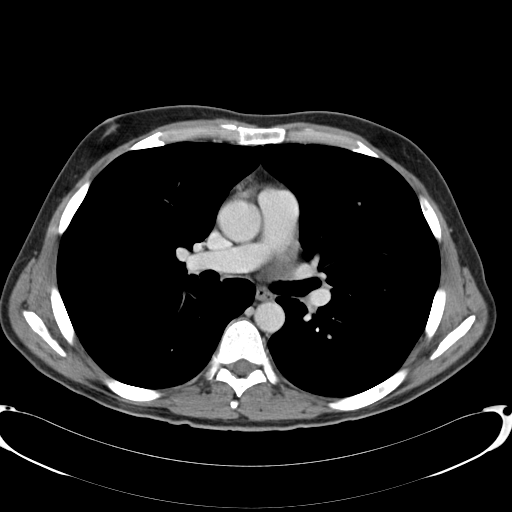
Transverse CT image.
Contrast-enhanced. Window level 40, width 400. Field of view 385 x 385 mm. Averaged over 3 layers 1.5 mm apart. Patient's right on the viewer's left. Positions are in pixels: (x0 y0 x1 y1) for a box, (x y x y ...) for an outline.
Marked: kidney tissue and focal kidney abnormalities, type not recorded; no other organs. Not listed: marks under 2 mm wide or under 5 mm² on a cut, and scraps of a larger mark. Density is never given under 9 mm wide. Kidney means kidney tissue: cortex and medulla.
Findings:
The slice lies above the level of the kidneys, by roughly 17 cm; no kidney tissue is cut.